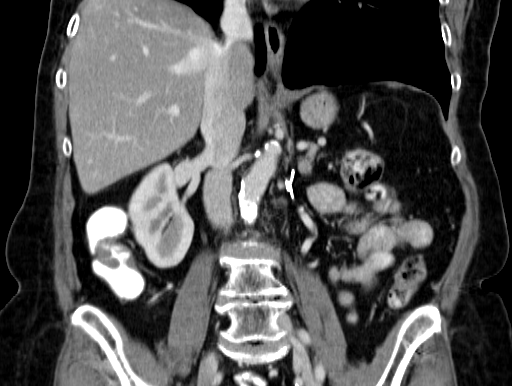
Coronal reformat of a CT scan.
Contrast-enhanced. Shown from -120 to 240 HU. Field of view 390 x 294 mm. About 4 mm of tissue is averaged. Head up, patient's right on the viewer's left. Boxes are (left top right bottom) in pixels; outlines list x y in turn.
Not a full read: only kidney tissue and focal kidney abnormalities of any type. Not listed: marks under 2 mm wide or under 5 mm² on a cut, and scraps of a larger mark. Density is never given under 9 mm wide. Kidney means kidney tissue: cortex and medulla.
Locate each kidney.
Right kidney tissue: outline (164 163 168 163 175 172 174 183 176 187 176 193 180 200 184 203 185 209 194 223 192 240 184 258 176 266 169 268 167 270 160 269 150 261 145 251 135 237 133 223 130 217 130 203 135 191 143 179 155 167). No left kidney on this image.
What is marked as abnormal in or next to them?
No focal abnormality is marked in the right kidney on this image.